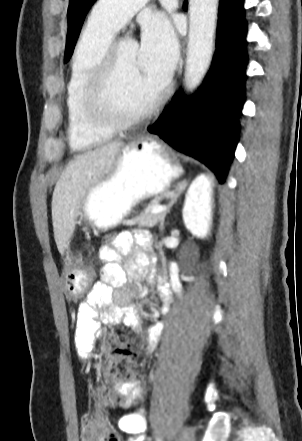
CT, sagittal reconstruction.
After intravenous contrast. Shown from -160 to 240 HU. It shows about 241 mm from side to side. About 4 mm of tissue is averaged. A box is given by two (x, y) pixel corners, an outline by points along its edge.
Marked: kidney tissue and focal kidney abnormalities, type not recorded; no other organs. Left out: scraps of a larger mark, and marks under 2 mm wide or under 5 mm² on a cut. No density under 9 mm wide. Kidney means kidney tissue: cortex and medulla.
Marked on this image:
Left kidney tissue: (182, 175)-(216, 240).
No focal abnormality is marked in the left kidney on this image.